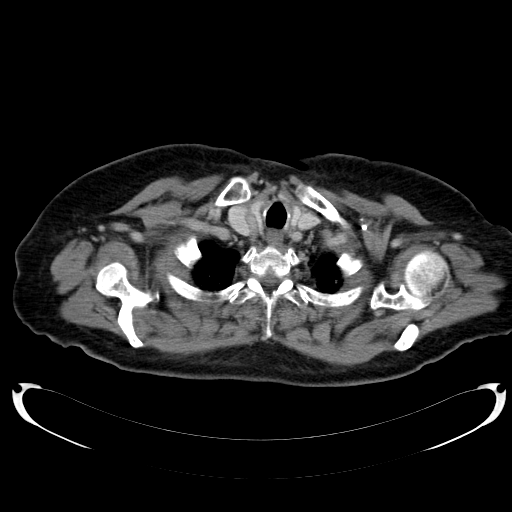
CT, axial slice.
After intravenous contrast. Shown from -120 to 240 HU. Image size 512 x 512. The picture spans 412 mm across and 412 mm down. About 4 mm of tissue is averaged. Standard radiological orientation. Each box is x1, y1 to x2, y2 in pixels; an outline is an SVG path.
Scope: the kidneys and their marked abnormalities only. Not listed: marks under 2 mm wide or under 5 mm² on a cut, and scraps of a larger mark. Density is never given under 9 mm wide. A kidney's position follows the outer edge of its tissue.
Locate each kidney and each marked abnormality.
This slice is about 24 cm above the level of the kidneys and shows no kidney.